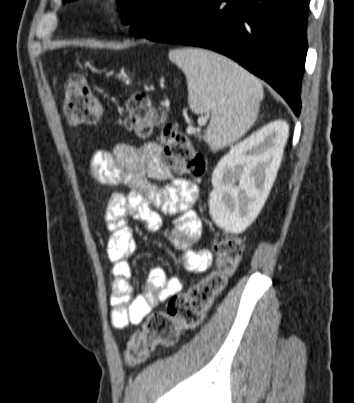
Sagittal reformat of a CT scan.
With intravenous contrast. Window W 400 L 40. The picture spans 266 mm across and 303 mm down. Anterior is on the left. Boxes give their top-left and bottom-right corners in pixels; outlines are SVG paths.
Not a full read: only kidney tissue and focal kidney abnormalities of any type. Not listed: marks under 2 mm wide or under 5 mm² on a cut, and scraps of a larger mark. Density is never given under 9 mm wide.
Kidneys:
Left kidney tissue: x1=206 y1=118 x2=291 y2=235.
The left kidney shows no marked lesion here.